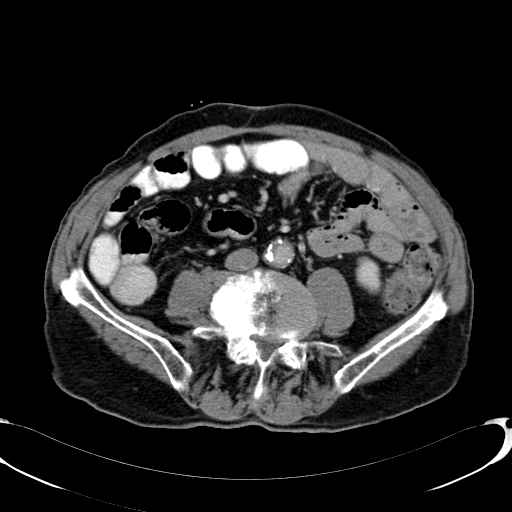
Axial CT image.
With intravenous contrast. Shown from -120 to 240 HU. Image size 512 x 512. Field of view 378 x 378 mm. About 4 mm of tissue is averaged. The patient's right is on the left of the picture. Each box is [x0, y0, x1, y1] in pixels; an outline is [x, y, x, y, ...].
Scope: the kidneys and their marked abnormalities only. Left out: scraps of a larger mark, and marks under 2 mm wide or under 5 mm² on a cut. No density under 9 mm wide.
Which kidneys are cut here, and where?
No right kidney on this image. Left kidney [354, 257, 383, 293], cut through its lower pole.
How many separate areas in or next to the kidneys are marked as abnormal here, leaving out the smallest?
None.
No abnormality is recorded in the left kidney on this cut.